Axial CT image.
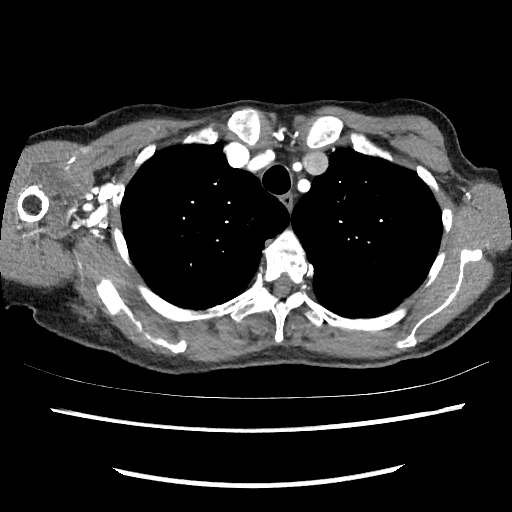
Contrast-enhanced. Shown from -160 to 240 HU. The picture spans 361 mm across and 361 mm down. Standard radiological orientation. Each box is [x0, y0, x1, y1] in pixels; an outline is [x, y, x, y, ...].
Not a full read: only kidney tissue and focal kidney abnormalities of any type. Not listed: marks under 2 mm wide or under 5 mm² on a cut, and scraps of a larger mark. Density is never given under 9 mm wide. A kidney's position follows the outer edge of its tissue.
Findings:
The slice lies above the level of the kidneys, by roughly 18 cm; no kidney tissue is cut.